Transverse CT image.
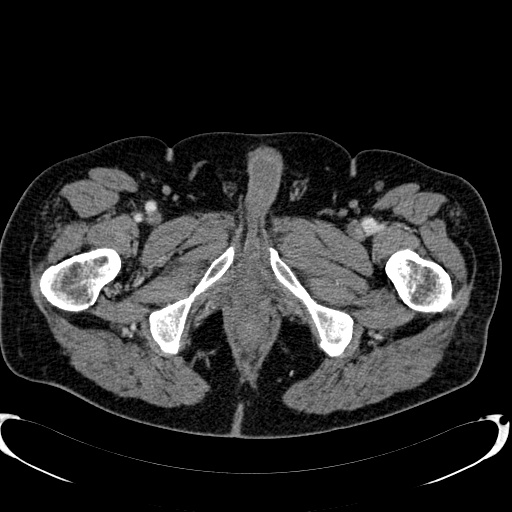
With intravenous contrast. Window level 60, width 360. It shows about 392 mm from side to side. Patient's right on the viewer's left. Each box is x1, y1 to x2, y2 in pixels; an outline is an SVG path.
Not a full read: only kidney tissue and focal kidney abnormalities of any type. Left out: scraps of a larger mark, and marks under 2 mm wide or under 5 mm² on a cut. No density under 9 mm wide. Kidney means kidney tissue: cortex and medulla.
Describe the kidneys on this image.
No kidney is on this slice, which lies roughly 19 cm below the level of the kidneys.